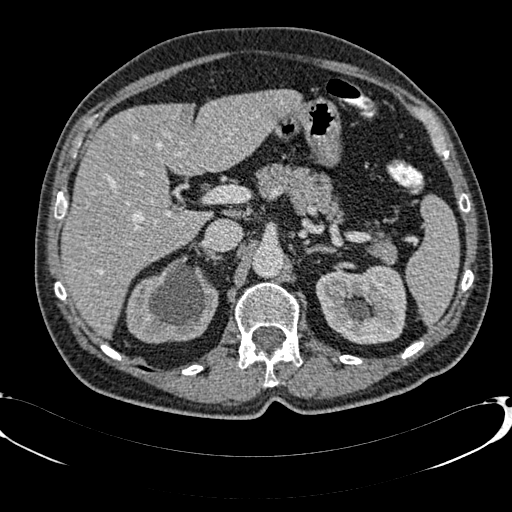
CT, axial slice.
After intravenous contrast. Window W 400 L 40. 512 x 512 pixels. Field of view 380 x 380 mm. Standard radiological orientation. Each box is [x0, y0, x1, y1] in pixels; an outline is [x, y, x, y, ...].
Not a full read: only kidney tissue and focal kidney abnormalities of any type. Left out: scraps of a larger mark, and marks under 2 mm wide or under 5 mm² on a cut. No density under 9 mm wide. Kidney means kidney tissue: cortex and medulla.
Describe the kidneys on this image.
The right renal parenchyma is at [126, 275, 220, 345], at the level of its upper pole. Left kidney [314, 265, 408, 346].
No abnormality is recorded in either kidney on this cut.